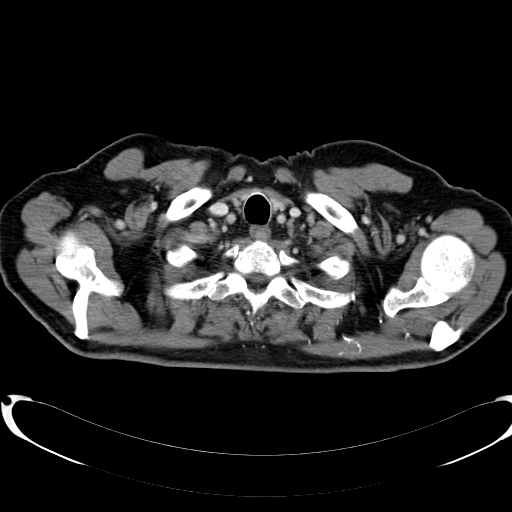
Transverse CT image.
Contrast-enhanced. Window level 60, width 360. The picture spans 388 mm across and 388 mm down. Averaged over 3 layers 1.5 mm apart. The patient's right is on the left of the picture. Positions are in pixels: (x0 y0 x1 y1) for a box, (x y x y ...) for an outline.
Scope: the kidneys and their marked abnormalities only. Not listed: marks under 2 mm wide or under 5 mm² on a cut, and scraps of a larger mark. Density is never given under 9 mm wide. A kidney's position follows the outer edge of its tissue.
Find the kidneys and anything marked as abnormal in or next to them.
This slice is roughly 29 cm above the level of the kidneys and shows no kidney.